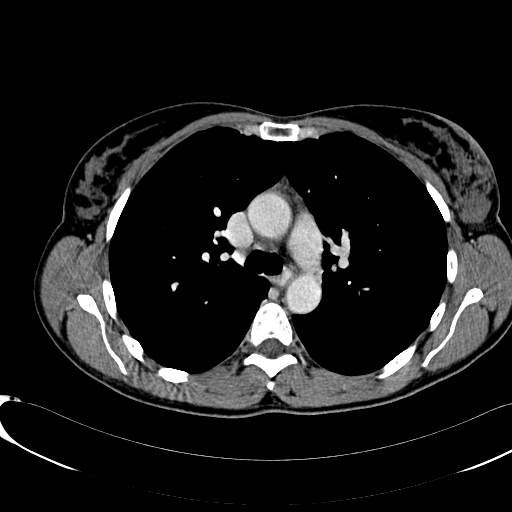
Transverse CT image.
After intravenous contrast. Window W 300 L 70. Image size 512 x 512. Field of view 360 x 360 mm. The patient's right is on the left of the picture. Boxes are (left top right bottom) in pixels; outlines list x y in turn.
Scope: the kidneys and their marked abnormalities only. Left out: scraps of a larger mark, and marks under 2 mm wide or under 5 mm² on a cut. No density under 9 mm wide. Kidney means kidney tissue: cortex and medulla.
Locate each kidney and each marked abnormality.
No kidney is on this slice, which lies roughly 15 cm above the level of the kidneys.